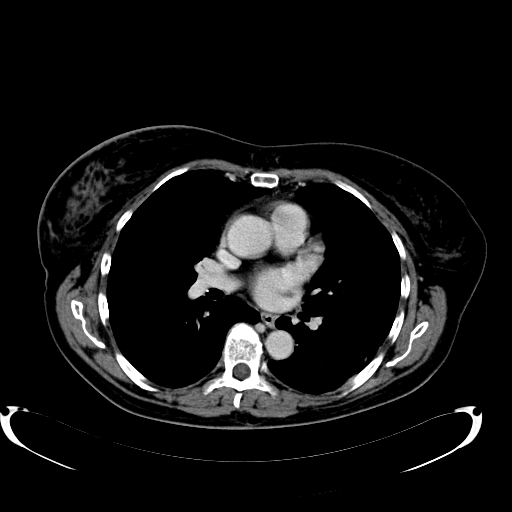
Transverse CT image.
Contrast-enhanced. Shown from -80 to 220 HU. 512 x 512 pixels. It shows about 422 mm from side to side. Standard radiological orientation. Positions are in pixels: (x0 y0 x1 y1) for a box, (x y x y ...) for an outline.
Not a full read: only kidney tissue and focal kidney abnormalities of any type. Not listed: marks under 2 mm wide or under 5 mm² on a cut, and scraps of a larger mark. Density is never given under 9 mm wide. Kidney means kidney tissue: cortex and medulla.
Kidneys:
No kidney is on this slice, which lies about 12 cm above the level of the kidneys.